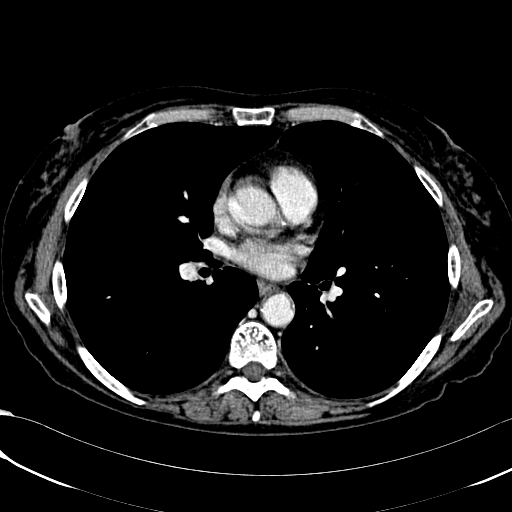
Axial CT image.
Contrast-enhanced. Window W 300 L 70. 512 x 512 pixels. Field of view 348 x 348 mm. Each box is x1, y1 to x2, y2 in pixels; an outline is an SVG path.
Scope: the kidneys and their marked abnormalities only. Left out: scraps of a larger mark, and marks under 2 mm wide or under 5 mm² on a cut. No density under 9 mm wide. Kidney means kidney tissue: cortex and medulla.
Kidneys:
This slice is about 13 cm above the level of the kidneys and shows no kidney.